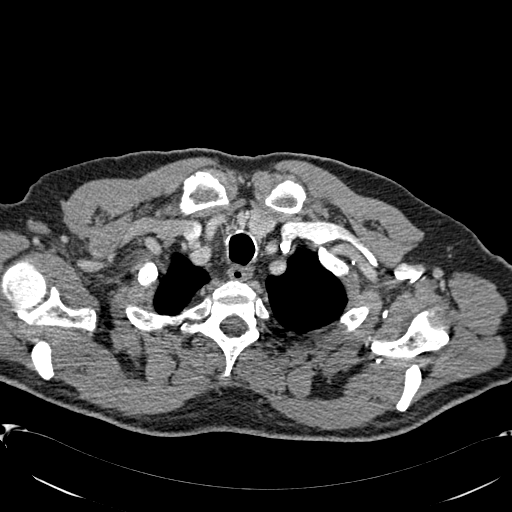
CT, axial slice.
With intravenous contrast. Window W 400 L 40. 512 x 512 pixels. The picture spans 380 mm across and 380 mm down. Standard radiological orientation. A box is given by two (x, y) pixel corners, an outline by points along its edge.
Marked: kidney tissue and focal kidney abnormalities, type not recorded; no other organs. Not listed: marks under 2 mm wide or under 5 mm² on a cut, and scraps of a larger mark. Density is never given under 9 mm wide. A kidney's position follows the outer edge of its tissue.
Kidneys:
This slice is about 27 cm above the level of the kidney and shows no kidney.